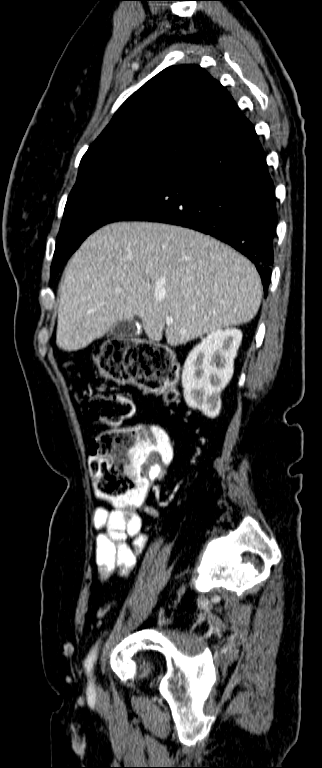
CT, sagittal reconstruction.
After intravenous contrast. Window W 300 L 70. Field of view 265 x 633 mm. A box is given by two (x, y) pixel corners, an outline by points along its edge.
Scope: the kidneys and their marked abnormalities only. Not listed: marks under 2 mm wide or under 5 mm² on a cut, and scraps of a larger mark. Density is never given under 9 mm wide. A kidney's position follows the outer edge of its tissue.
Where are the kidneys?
Right kidney tissue: outline (216, 329) (239, 329) (241, 331) (242, 337) (237, 350) (237, 356) (233, 363) (232, 378) (220, 396) (220, 413) (212, 419) (200, 413) (198, 410) (192, 409) (187, 404) (183, 393) (182, 373) (184, 363) (192, 349) (204, 337) (206, 337) (209, 333).
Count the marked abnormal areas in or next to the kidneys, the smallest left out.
None.
No abnormality is recorded in the right kidney on this cut.